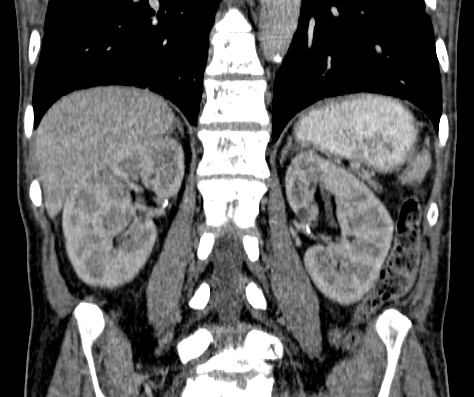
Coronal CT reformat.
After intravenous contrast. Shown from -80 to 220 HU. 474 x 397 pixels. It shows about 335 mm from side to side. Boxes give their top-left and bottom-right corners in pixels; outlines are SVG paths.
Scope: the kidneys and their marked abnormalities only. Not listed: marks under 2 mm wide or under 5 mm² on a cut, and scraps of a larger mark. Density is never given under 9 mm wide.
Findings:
The right renal parenchyma is at x1=60 y1=136 x2=186 y2=291. Left kidney x1=283 y1=151 x2=396 y2=308.
Left renal focal lesion, at x1=295 y1=209 x2=308 y2=220; only its edge is cut here.